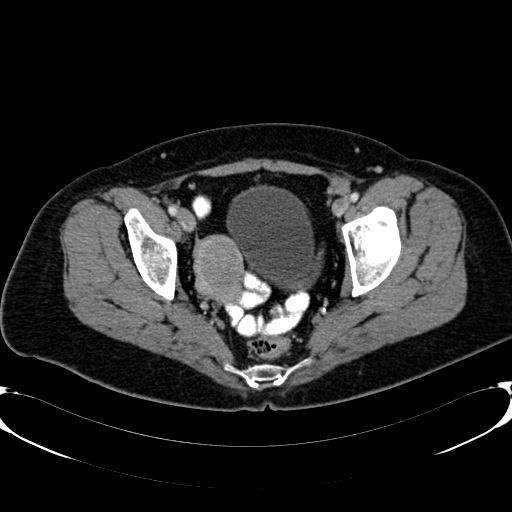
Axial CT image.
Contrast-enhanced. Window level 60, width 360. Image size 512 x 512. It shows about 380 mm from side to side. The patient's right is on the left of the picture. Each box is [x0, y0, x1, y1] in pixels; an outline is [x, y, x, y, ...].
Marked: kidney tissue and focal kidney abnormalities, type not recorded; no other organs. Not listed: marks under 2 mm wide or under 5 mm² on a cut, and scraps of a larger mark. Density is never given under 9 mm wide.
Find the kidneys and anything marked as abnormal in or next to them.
The slice lies below the level of the kidney, by roughly 12 cm; no kidney tissue is cut.